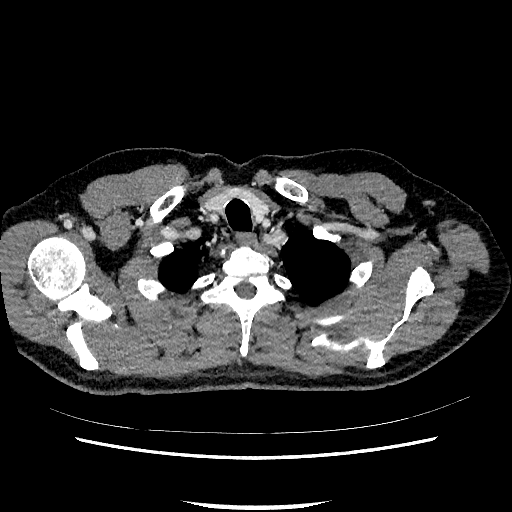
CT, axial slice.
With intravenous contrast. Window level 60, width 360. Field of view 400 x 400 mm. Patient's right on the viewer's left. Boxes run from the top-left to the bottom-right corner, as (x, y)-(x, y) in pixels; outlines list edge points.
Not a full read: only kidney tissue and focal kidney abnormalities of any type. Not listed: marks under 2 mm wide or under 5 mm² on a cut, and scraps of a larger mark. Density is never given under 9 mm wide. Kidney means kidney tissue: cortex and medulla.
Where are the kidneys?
The slice lies above the level of the kidneys, by about 25 cm; no kidney tissue is cut.
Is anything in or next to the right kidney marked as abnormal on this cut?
No.
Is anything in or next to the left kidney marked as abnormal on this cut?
No.